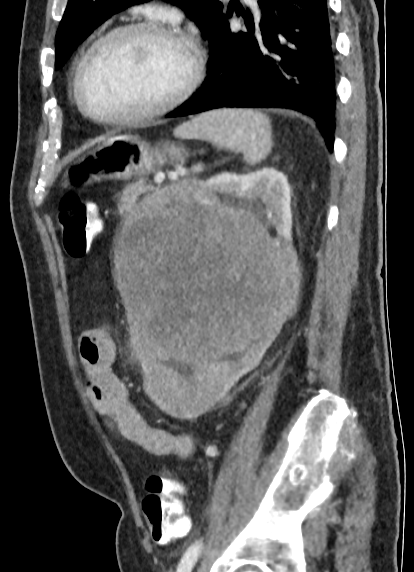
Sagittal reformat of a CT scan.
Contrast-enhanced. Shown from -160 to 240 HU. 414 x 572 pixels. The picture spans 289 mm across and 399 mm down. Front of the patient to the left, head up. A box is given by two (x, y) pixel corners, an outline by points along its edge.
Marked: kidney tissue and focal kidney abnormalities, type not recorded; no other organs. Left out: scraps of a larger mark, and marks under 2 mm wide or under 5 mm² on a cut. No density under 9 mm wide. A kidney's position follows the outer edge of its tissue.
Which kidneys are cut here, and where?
Left kidney tissue: outline (265, 167) (274, 168) (282, 172) (288, 178) (292, 188) (291, 212) (293, 218) (293, 249) (284, 243) (280, 243) (270, 238) (267, 229) (263, 225) (257, 224) (255, 221) (258, 219) (246, 211) (239, 211) (223, 207) (220, 204) (220, 201) (216, 193) (212, 189) (198, 182) (200, 179) (207, 179) (222, 173) (249, 173).
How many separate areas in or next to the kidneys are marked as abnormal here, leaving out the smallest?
One.
The left kidney has a lesion of 169 x 131 mm, outline (184, 178) (199, 178) (199, 183) (216, 191) (218, 198) (224, 207) (240, 211) (247, 211) (257, 218) (259, 218) (255, 222) (257, 223) (264, 225) (267, 228) (271, 238) (278, 240) (281, 243) (285, 243) (296, 251) (296, 258) (300, 274) (299, 296) (291, 312) (292, 315) (283, 323) (276, 338) (273, 340) (261, 359) (245, 374) (238, 384) (232, 389) (231, 393) (228, 396) (232, 400) (229, 402) (216, 402) (200, 416) (189, 420) (178, 419) (173, 415) (168, 414) (162, 410) (146, 393) (143, 373) (139, 364) (132, 357) (129, 350) (129, 316) (114, 286) (114, 237) (122, 226) (124, 215) (131, 213) (136, 208) (137, 205) (143, 201) (155, 188) (161, 188) (173, 184); attenuation near 50 HU.